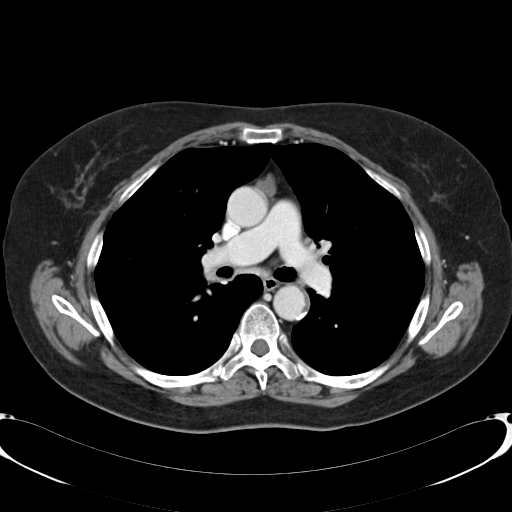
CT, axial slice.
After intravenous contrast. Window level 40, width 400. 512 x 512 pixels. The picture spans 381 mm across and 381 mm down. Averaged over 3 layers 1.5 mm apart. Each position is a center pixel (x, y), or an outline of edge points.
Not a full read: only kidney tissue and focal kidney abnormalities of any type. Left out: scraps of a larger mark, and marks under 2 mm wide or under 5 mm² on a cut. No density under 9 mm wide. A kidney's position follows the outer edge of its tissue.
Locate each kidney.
The slice lies above the level of the kidney, by about 15 cm; no kidney tissue is cut.
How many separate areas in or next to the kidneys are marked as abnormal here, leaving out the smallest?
None.